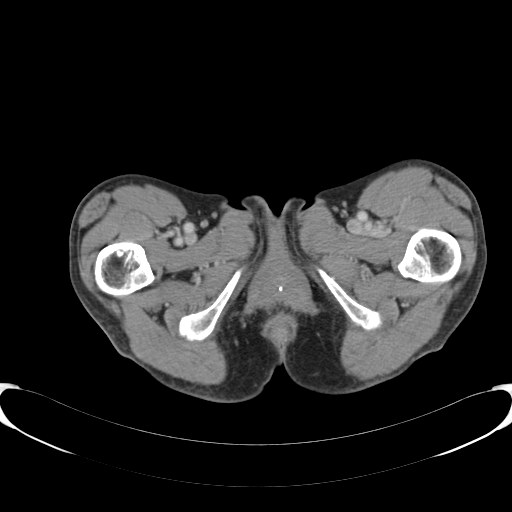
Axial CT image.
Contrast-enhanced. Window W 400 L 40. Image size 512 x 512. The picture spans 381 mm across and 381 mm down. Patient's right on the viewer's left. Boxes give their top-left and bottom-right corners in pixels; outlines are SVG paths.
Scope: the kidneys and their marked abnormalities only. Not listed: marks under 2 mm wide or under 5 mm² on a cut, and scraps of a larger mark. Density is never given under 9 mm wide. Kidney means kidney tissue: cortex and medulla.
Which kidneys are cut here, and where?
This slice is roughly 19 cm below the level of the kidneys and shows no kidney.
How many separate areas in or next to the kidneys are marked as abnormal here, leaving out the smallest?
None.